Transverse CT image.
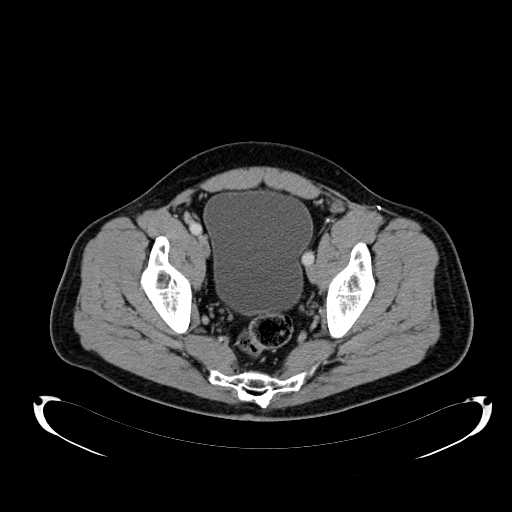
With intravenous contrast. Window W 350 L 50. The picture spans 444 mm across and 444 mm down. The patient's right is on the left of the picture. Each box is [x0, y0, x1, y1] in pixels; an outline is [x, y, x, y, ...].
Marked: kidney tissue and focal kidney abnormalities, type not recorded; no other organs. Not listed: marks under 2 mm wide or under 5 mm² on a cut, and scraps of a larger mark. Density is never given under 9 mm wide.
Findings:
This slice is roughly 13 cm below the level of the kidneys and shows no kidney.